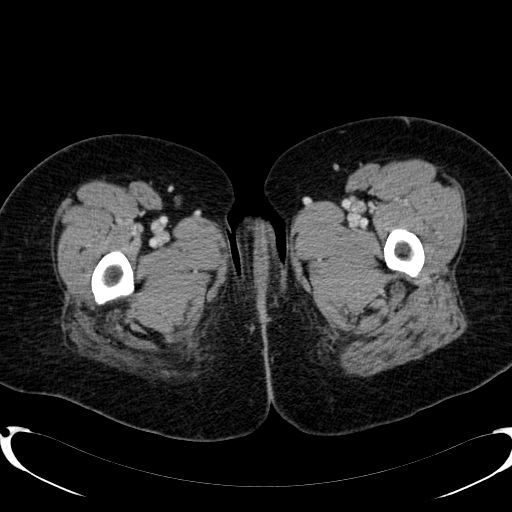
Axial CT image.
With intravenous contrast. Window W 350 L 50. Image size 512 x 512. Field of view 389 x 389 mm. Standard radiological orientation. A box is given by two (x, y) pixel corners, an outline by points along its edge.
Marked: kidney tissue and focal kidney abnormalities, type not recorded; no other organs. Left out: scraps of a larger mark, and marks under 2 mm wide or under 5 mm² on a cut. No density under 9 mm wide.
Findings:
The slice lies below the level of the kidneys, by roughly 26 cm; no kidney tissue is cut.